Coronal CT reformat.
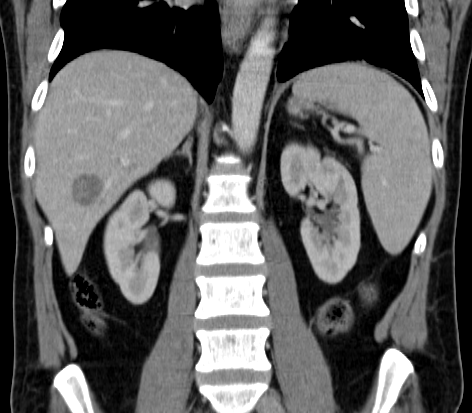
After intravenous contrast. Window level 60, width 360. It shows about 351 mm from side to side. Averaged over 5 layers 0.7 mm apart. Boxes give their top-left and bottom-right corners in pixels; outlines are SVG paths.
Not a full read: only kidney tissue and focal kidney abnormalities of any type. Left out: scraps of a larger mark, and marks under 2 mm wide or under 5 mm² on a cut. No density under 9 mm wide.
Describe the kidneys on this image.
Right kidney tissue: outline M157 180H168L172 184L174 189L173 204L167 208L156 203H154L151 206L147 222L141 229L140 235L137 237L136 242L133 246V252L138 258L140 259L148 249L156 248L159 254V276L152 296L144 304H132L124 296V294L114 281L109 271L105 257L104 246L106 227L113 213L133 191L140 190L145 192L148 196L149 186Z. Left kidney tissue: outline M290 144L313 147L319 152L322 158L326 156L334 157L347 169L354 180L358 194L361 245L358 257L353 268L338 284H327L317 276L301 239V223L305 218H310L321 232L331 236L335 225L336 207L331 201L325 200L310 184L308 185L296 197L290 196L286 191L282 183L280 166L282 153L284 149Z.
No focal lesion is recorded in either kidney on this cut.